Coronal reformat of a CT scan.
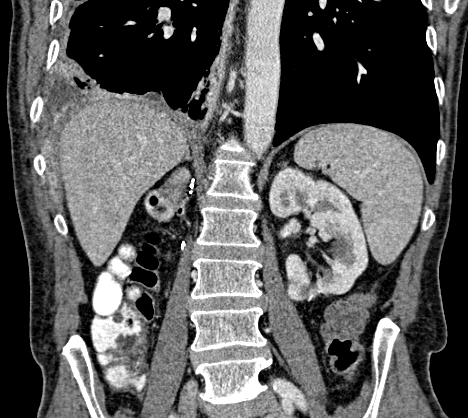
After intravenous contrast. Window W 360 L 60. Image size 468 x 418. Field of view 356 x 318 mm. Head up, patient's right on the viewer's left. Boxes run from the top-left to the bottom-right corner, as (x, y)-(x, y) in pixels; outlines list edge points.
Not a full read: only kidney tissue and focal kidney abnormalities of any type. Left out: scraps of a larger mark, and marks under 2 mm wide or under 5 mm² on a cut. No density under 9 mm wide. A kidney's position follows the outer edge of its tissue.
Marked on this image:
There is no right kidney. Left kidney (267, 167)-(370, 302).
[{"finding": "focal lesion", "kidney": "left", "notes": "seen only at its margin on this cut", "location": "(286, 278)-(299, 286)"}]